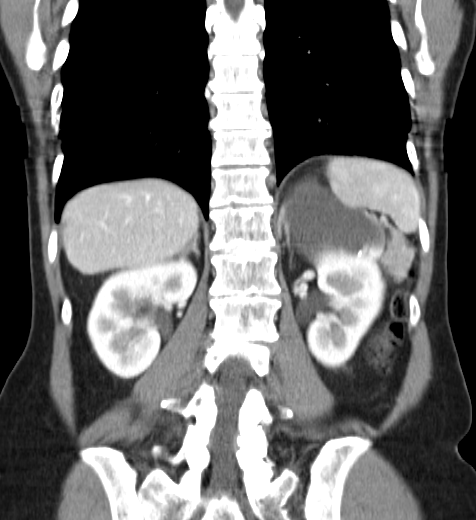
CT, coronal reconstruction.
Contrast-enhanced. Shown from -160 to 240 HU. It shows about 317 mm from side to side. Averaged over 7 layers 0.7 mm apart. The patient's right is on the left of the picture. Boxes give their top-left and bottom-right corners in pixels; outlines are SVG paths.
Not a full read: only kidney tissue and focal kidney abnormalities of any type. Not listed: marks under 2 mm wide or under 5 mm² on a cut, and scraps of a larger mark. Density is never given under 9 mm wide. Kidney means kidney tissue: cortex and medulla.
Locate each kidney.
Right kidney tissue: x1=86 y1=258 x2=198 y2=380. Left kidney x1=306 y1=250 x2=386 y2=370.
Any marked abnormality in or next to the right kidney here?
No. No focal abnormality is marked in the right kidney on this image.
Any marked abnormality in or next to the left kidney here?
No. The left kidney shows no marked lesion here.